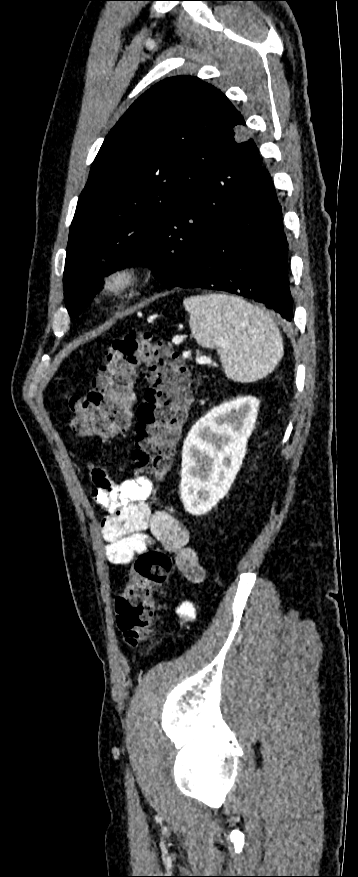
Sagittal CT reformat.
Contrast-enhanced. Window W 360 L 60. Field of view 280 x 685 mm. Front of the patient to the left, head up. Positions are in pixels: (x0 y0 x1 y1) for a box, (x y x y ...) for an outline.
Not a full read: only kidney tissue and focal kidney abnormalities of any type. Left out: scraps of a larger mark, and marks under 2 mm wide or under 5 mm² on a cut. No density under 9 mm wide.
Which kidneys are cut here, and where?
The left renal parenchyma is at (178 393 261 518).
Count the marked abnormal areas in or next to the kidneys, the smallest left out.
None.
No focal abnormality is recorded in the left kidney on this cut.